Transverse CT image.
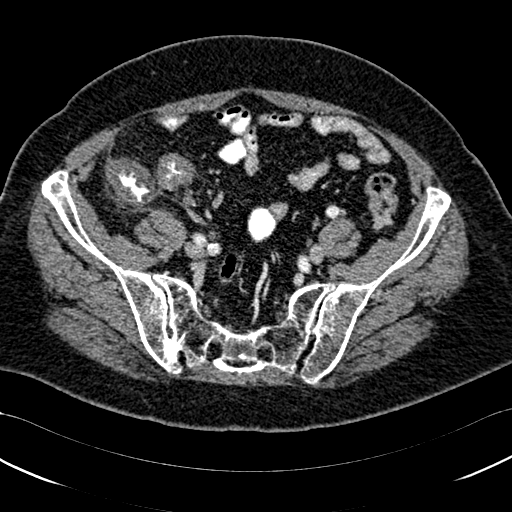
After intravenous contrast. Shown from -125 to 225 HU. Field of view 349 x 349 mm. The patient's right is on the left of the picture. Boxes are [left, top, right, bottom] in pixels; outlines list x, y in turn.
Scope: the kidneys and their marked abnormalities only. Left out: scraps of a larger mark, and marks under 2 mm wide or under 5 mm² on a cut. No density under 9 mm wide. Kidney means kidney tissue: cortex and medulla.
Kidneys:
This slice is about 8 cm below the level of the kidneys and shows no kidney.